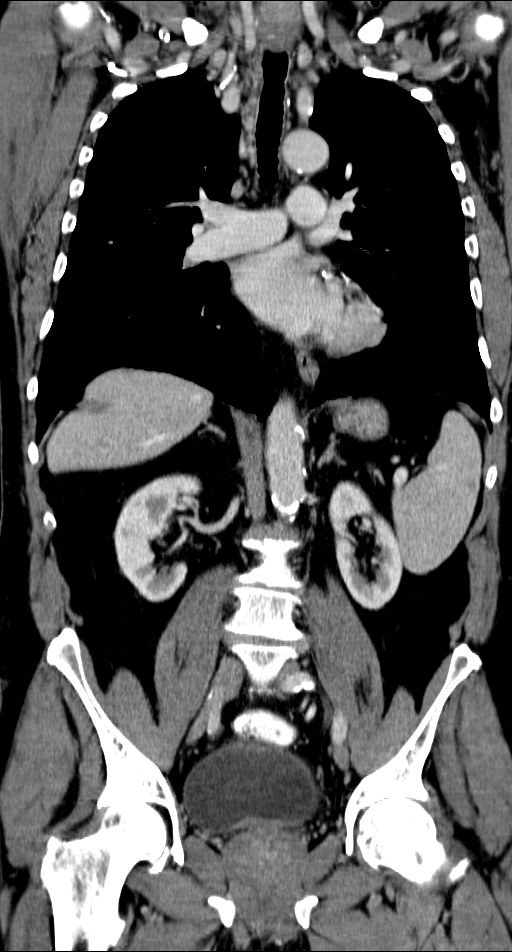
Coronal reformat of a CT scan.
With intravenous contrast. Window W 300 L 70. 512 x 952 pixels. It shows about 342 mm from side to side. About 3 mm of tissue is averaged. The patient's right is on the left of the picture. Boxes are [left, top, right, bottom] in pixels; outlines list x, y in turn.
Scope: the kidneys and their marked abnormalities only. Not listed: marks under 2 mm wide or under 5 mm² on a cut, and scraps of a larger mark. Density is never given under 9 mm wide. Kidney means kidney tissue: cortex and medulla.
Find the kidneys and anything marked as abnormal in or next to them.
Right kidney [113, 473, 201, 604]. Left kidney tissue: [327, 480, 404, 613].
No abnormality is recorded in the right kidney on this cut.